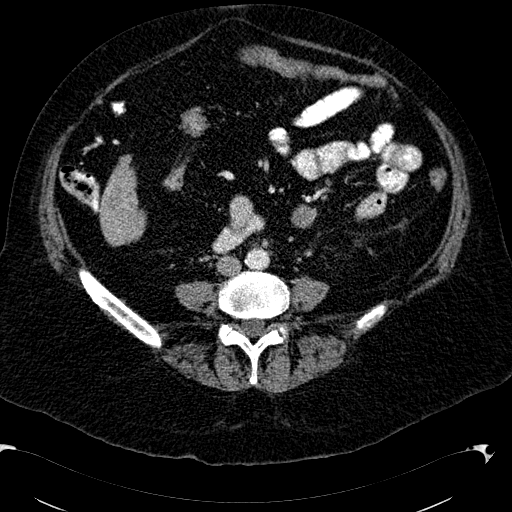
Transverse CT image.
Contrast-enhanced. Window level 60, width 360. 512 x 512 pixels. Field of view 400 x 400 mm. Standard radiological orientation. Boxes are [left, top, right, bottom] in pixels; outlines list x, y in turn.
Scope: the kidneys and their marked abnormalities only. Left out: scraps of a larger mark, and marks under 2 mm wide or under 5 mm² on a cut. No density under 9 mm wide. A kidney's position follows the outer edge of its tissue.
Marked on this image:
This slice is less than 3 cm below the level of the kidneys and shows no kidney.